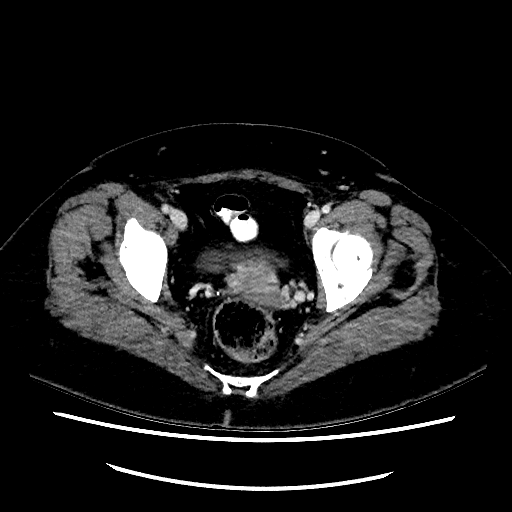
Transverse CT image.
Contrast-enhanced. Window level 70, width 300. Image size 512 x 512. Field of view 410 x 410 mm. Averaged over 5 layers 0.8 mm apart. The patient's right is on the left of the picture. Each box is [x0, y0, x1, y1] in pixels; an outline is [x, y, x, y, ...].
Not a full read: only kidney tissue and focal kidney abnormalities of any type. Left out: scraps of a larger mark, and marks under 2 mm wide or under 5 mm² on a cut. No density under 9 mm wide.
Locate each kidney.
This slice is roughly 11 cm below the level of the kidneys and shows no kidney.
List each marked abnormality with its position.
None.